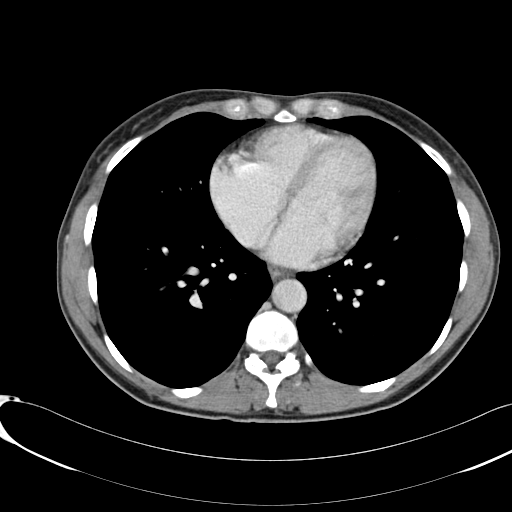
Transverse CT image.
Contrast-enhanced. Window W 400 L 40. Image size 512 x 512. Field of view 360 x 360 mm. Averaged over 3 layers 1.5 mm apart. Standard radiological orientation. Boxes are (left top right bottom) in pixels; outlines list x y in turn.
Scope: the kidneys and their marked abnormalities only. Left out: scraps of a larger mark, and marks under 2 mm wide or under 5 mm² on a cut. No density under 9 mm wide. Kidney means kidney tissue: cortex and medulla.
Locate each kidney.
No kidney is on this slice, which lies about 6 cm above the level of the kidneys.
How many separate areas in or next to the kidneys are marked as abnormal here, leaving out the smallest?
None.